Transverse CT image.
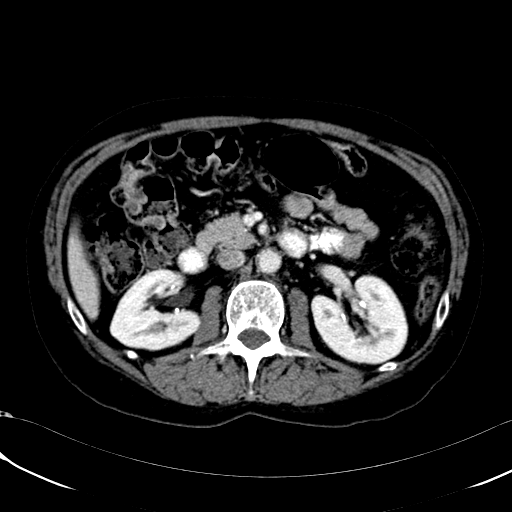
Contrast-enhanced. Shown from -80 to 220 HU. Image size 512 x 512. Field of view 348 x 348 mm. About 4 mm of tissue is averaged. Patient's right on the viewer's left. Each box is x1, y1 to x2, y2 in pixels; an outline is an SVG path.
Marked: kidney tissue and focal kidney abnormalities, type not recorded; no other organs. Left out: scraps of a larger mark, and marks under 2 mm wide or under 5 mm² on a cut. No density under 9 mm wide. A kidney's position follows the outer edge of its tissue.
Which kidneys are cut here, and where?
Right kidney tissue: outline M160 270H170L180 273L182 274L183 280L177 287H169L164 293L151 295L147 299L148 301L144 307V309L148 311L154 310L165 314L193 312L197 315L199 319V326L195 332L185 341L172 347L164 348L159 351H147L144 349H138V347H128L125 344L119 342L115 337H113L110 334V321L114 315V312L119 301L129 290L145 275Z, cut through its middle third. Left kidney tissue: outline M366 276L377 277L382 280L394 292L402 306L408 324L407 337L404 346L399 352L400 354L396 357L388 359L384 363H363L360 361L348 360L335 354L318 333L311 310V302L317 296H326L334 299L343 308L353 333L359 337L367 335L370 330L369 323L364 319V312L367 308V306L363 303V300L358 296L357 291L355 289V284L357 281L362 277Z.
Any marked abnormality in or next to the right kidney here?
No. No lesion is recorded in the right kidney on this cut.
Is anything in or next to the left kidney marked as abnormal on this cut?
No. The left kidney shows no marked lesion here.